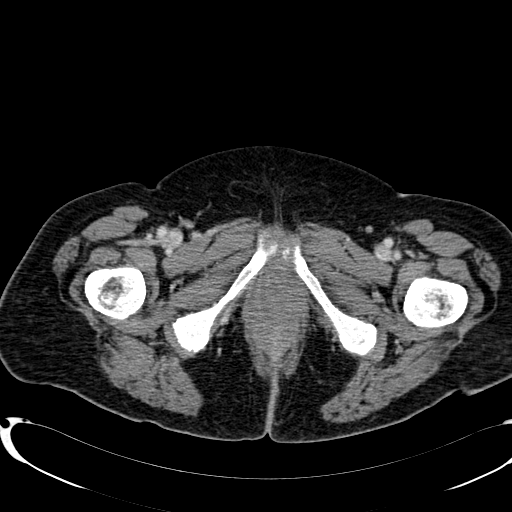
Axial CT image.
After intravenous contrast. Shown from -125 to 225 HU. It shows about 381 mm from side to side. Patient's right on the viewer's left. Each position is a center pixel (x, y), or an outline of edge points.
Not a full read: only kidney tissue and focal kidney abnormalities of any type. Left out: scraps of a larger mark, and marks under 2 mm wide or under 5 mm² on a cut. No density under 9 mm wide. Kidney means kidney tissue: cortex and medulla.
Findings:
This slice is roughly 20 cm below the level of the kidneys and shows no kidney.